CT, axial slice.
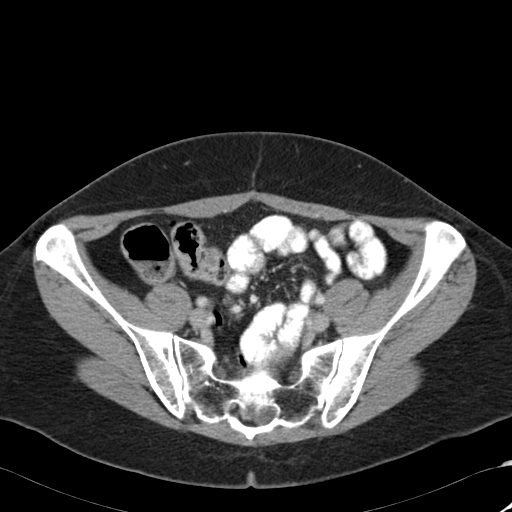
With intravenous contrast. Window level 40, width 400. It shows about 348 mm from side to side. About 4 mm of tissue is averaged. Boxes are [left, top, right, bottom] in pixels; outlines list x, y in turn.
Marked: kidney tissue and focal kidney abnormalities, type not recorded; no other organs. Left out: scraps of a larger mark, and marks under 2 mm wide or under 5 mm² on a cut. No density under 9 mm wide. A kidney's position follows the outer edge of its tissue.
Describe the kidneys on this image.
No kidney is on this slice, which lies about 5 cm below the level of the kidneys.